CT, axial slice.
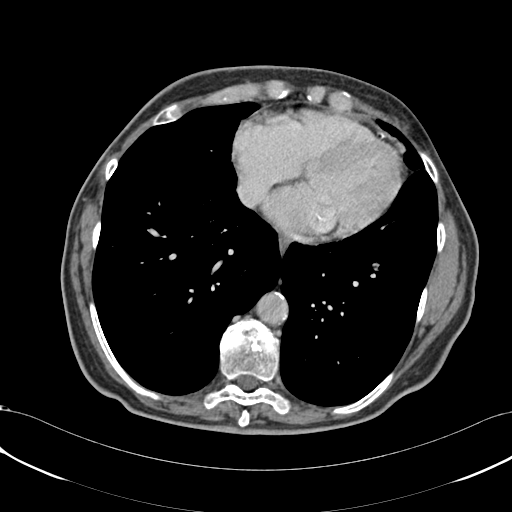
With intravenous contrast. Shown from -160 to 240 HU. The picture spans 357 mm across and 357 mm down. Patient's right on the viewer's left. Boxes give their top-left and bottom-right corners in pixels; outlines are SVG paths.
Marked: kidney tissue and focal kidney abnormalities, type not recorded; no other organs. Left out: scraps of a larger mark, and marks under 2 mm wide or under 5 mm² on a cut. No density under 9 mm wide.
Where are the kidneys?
No kidney is on this slice, which lies roughly 11 cm above the level of the kidneys.
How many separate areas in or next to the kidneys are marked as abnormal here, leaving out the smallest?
None.